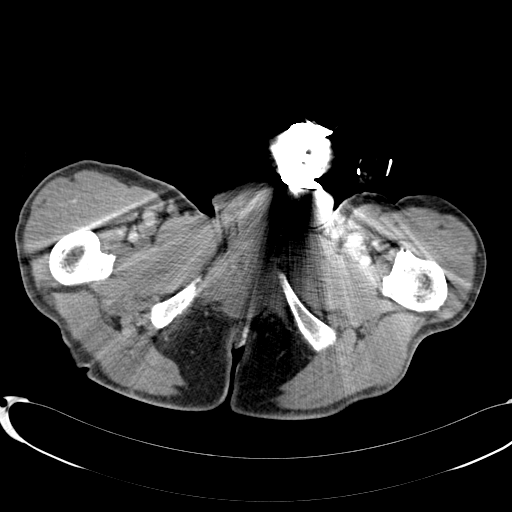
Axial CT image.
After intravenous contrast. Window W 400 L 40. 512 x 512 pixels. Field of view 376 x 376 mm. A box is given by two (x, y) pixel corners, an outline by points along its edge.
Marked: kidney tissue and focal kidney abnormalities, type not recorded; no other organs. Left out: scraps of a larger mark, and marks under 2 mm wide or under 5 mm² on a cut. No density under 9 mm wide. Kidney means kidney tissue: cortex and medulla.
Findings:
The slice lies below the level of the kidneys, by about 25 cm; no kidney tissue is cut.